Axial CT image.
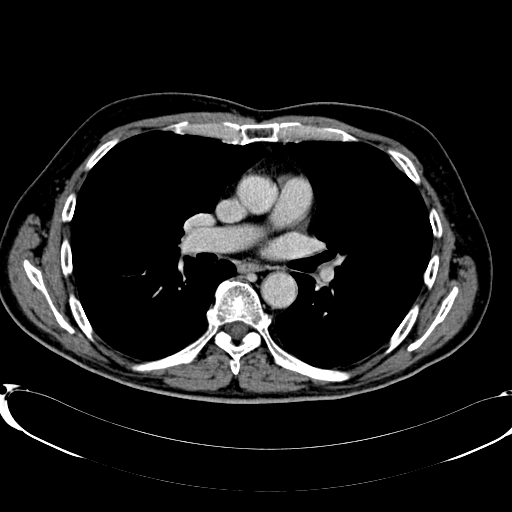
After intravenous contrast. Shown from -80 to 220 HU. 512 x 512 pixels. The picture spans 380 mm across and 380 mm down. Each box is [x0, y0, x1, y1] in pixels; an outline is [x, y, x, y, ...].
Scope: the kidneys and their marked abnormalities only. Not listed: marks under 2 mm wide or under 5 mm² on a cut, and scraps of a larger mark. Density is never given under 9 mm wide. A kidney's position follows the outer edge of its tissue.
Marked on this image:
No kidney is on this slice, which lies about 19 cm above the level of the kidney.